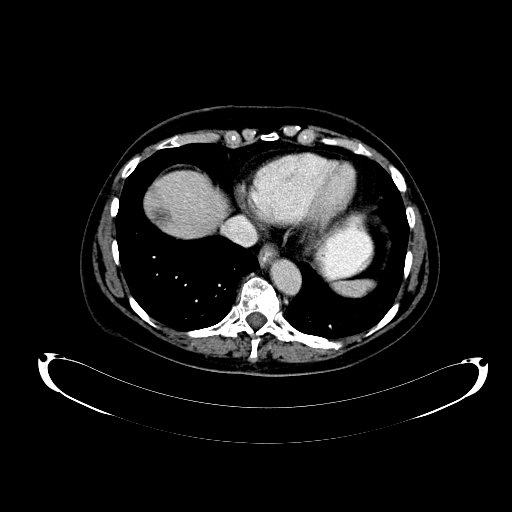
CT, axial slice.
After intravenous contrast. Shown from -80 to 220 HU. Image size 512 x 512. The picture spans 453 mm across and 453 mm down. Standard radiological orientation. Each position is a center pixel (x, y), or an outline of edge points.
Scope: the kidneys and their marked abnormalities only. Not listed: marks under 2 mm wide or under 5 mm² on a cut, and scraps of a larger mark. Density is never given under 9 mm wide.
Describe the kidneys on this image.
No kidney is on this slice, which lies roughly 6 cm above the level of the kidneys.